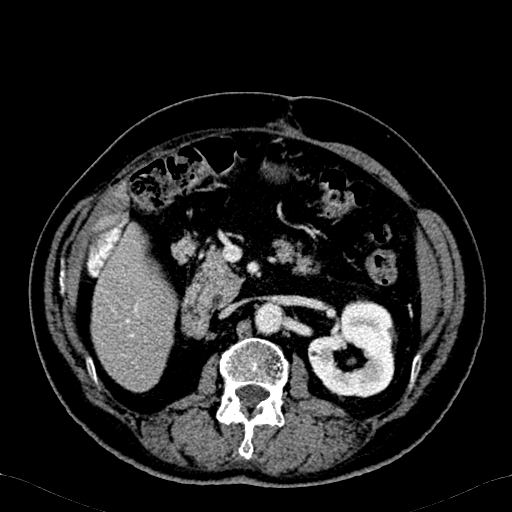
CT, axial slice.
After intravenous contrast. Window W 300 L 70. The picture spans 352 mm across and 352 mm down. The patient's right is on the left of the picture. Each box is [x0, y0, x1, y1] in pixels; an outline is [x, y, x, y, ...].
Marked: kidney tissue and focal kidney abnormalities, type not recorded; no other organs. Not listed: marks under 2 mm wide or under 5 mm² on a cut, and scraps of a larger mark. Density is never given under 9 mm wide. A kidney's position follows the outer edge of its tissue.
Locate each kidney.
There is no right kidney. The left renal parenchyma is at [306, 298, 396, 399].
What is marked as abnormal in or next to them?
- Left renal focal abnormality, at [310, 350, 319, 358]; smaller than 5 mm in this plane.